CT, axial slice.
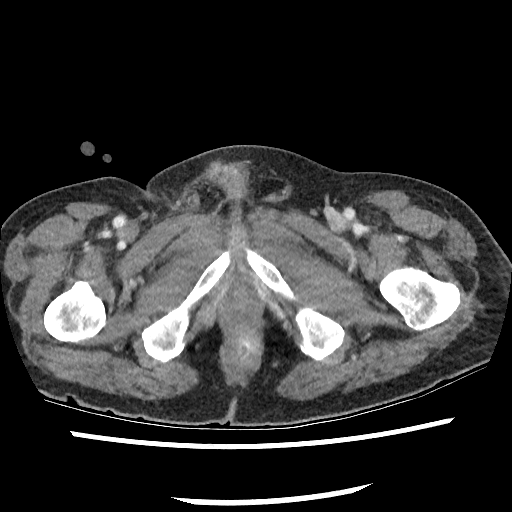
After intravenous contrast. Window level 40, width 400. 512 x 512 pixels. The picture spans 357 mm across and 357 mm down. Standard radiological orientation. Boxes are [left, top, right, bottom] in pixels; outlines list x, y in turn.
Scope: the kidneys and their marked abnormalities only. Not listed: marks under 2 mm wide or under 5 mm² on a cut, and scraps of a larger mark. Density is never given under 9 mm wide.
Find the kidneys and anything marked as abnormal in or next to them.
No kidney is on this slice, which lies about 15 cm below the level of the kidneys.